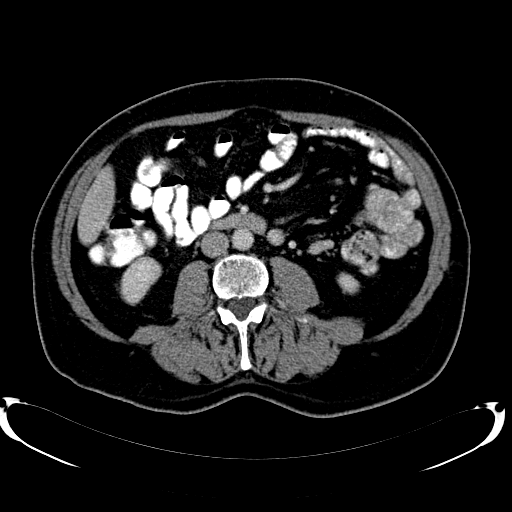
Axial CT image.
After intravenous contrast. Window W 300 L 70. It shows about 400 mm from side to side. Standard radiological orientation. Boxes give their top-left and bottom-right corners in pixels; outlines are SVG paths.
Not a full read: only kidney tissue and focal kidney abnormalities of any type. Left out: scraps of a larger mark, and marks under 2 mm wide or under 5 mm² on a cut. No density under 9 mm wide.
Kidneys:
Right kidney tissue: outline M142 257H148L149 259L155 260L161 266V274L159 279L151 286L150 291L140 302L129 303L124 300L122 294L123 274L125 270L133 262L141 259Z; the slice crosses its lower pole. Left kidney tissue: outline M343 273L352 275L360 283V289L358 290L357 293L349 294L344 292L340 288L337 278L339 274Z; the slice crosses its lower pole.
No focal abnormality is marked in either kidney on this image.